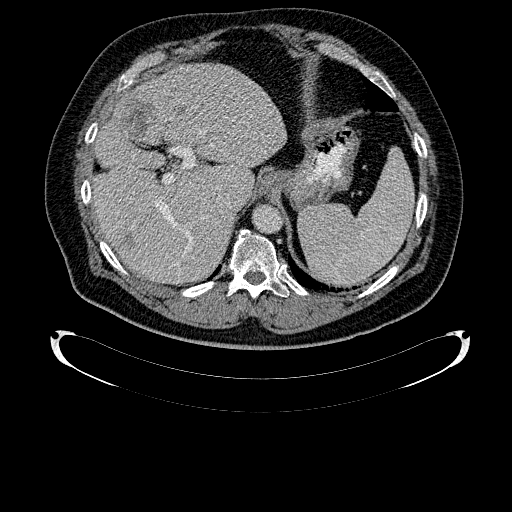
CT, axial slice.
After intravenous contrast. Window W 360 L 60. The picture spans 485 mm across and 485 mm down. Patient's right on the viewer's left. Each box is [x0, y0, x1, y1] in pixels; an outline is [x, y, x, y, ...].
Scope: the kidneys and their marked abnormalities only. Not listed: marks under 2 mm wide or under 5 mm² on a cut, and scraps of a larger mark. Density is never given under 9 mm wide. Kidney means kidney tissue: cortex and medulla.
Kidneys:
The slice lies above the level of the kidneys, by about 3 cm; no kidney tissue is cut.